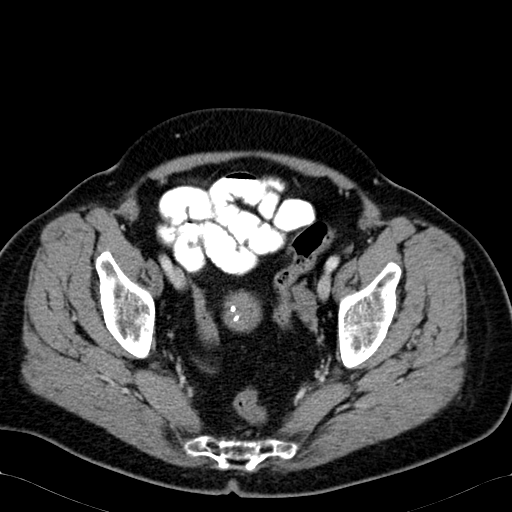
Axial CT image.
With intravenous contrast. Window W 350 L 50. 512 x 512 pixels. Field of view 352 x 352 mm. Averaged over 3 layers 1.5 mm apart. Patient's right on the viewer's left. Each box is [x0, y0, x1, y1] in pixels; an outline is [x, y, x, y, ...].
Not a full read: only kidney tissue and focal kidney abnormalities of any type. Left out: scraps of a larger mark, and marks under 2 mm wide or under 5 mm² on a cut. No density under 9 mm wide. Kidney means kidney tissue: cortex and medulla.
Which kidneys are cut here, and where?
This slice is about 12 cm below the level of the kidney and shows no kidney.
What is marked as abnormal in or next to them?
None.